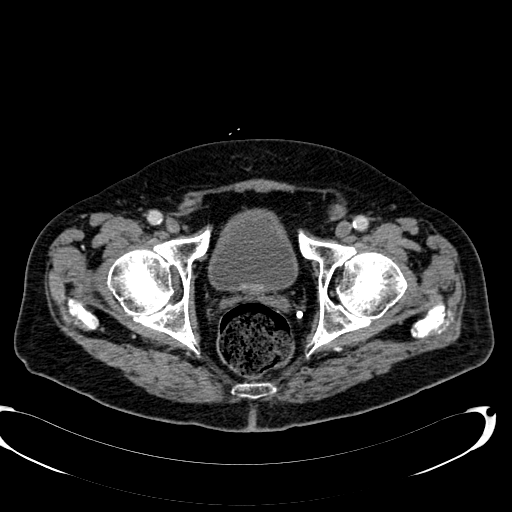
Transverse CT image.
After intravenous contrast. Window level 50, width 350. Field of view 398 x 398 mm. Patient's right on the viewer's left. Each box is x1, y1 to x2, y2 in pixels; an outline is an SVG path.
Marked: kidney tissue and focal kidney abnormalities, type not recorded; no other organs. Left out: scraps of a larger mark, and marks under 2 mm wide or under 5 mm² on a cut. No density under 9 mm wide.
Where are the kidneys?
The slice lies below the level of the kidneys, by roughly 19 cm; no kidney tissue is cut.
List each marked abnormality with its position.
None.